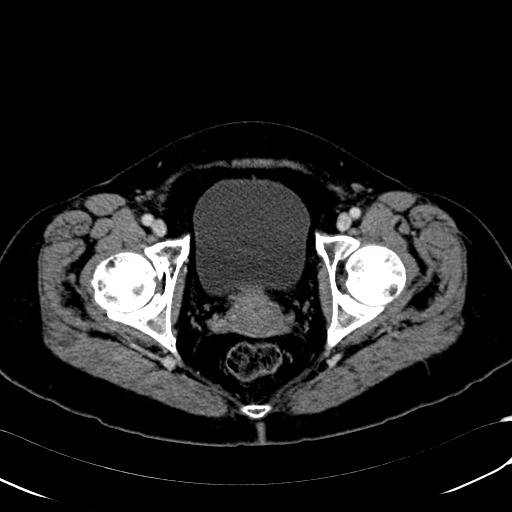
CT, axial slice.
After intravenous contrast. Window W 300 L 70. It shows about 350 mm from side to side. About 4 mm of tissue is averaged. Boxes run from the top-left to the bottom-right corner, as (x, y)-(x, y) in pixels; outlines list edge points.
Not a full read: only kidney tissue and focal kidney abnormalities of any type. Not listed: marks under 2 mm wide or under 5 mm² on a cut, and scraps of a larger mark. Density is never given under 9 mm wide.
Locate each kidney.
No kidney is on this slice, which lies about 15 cm below the level of the kidneys.
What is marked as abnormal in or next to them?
None.